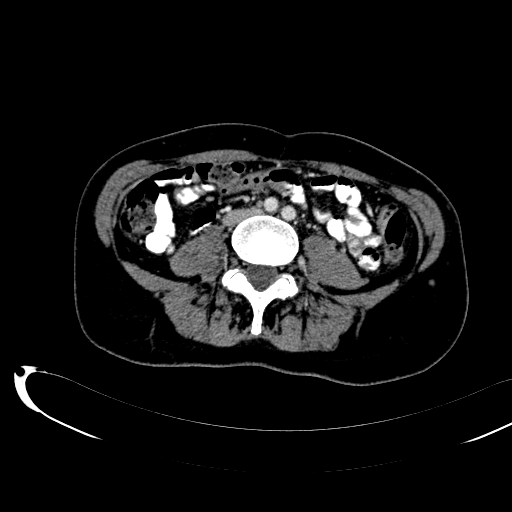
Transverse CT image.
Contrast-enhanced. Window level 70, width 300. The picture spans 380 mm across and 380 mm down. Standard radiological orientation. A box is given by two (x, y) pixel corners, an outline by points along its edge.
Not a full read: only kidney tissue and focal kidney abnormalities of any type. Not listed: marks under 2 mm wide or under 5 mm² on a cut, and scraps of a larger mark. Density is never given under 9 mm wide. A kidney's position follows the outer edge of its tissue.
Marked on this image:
The slice lies below the level of the kidneys, by about 3 cm; no kidney tissue is cut.